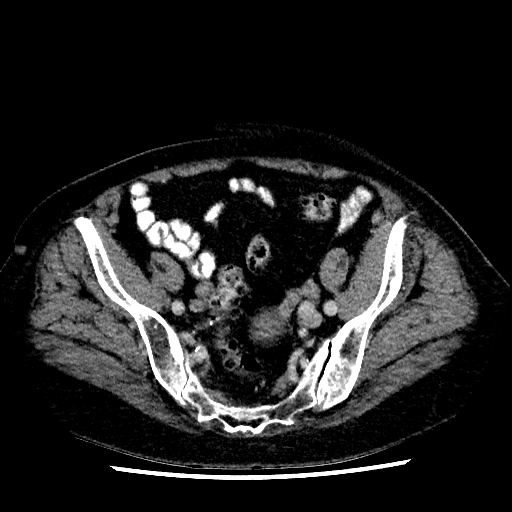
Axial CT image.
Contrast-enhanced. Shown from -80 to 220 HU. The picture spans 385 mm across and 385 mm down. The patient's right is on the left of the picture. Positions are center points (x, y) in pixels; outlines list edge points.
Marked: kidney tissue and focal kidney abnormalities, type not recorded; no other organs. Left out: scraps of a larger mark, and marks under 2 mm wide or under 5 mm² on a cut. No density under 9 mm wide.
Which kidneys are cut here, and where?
The slice lies below the level of the kidneys, by roughly 10 cm; no kidney tissue is cut.
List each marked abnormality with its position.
None.